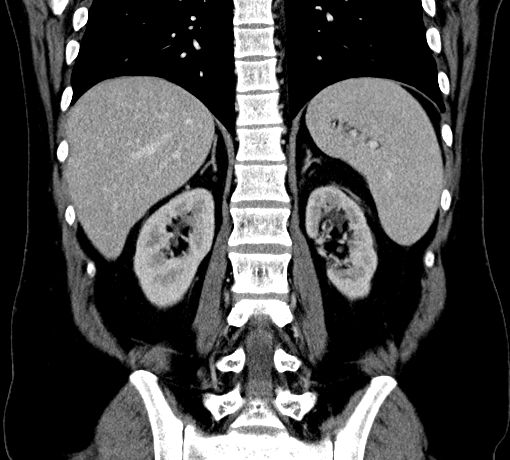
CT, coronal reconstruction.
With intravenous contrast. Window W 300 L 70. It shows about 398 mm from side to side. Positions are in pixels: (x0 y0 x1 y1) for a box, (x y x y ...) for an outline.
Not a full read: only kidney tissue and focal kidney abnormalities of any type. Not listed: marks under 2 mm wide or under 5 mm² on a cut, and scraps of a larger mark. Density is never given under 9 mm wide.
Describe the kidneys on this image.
Right kidney (133 186 216 309). Left kidney (303 183 380 302).
No focal abnormality is marked in either kidney on this image.